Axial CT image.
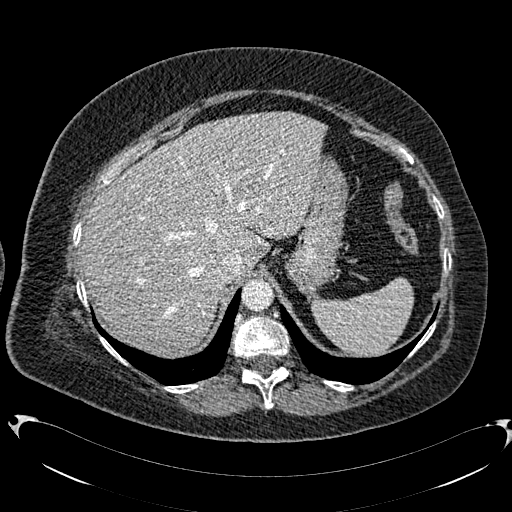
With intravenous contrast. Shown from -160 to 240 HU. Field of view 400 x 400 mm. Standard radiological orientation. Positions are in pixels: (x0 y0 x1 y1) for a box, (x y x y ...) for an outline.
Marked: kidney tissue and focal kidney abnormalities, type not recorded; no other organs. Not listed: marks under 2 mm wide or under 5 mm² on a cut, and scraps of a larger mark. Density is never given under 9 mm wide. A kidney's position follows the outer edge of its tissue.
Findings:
The slice lies above the level of the kidneys, by about 3 cm; no kidney tissue is cut.